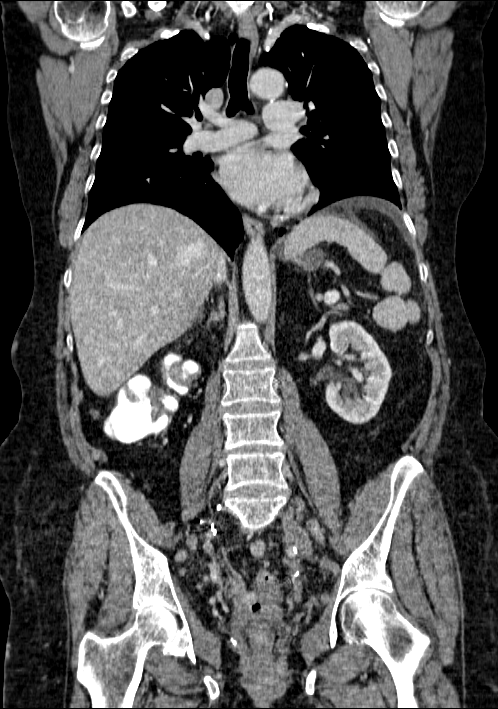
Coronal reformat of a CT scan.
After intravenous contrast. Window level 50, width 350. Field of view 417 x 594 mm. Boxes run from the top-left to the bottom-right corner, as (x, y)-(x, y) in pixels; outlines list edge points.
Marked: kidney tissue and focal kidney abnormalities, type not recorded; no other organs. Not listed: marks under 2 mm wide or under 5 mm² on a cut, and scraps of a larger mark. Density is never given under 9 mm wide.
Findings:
The right kidney is not seen on this cut. Left kidney tissue: outline (344, 320) (353, 320) (360, 324) (364, 330) (367, 331) (374, 338) (391, 366) (392, 378) (389, 383) (385, 399) (382, 402) (380, 410) (375, 417) (366, 424) (351, 424) (348, 421) (345, 421) (332, 410) (326, 399) (326, 385) (334, 384) (336, 385) (340, 394) (346, 399) (362, 399) (364, 396) (363, 389) (368, 382) (369, 373) (366, 370) (366, 363) (362, 360) (360, 353) (350, 347) (342, 356) (338, 356) (338, 354) (335, 353) (331, 347) (330, 328) (332, 324) (336, 324).
Area marked in the left renal sinus, at (312, 368)-(344, 382); seen only at its margin on this cut; like every area marked in the sinus, possibly part of the collecting system rather than a lesion.
Area marked in the left renal sinus, at (341, 380)-(357, 395); attenuation near 20 HU, darker than the nearby kidney tissue (about 70 HU).